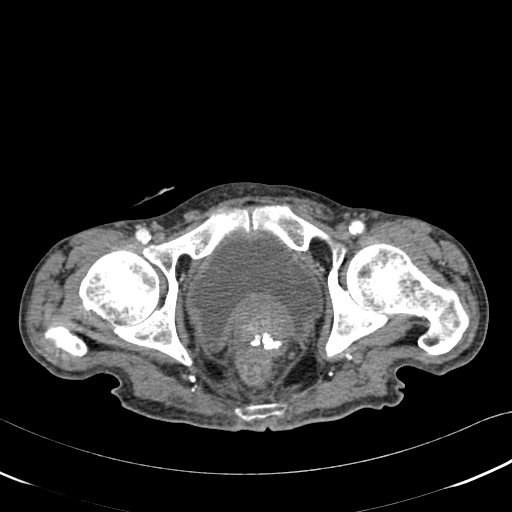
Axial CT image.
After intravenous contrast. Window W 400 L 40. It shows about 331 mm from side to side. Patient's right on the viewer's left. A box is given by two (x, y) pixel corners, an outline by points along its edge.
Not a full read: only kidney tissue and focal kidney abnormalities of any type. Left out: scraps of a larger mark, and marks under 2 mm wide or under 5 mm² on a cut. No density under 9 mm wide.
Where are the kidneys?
This slice is about 20 cm below the level of the kidneys and shows no kidney.
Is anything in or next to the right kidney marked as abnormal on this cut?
No.
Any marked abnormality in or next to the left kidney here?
No.